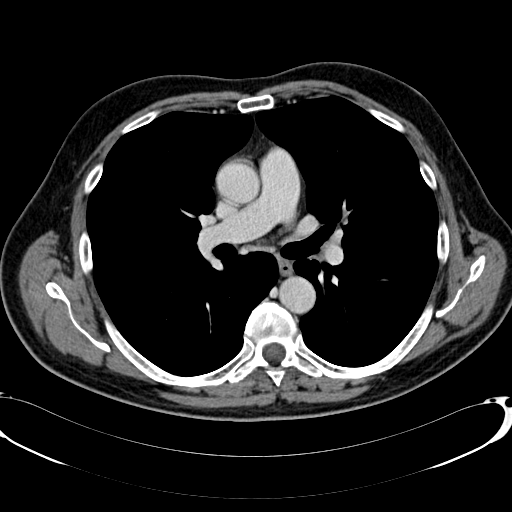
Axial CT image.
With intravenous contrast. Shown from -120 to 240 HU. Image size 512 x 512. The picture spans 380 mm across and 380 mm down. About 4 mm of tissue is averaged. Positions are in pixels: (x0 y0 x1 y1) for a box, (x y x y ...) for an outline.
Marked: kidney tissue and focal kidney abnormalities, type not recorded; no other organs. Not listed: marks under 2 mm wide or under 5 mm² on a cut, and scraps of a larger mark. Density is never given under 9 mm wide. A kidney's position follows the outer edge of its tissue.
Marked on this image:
This slice is roughly 13 cm above the level of the kidneys and shows no kidney.